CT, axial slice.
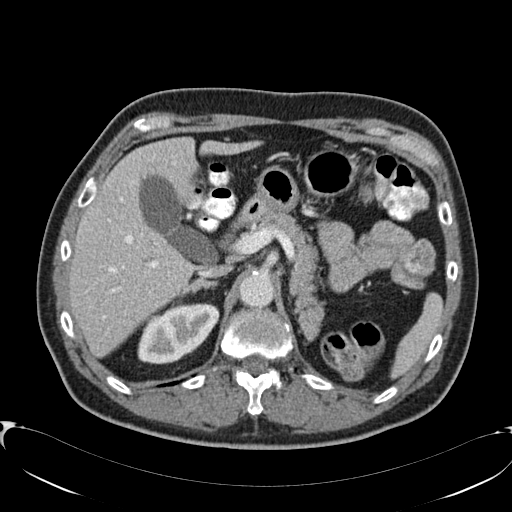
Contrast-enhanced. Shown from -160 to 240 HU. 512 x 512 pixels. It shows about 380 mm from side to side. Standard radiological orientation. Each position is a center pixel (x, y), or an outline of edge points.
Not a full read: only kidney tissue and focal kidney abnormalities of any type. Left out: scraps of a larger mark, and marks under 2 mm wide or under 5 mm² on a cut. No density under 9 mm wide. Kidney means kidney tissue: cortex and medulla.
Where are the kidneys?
Right kidney tissue: outline (192, 304) (209, 304) (219, 312) (219, 319) (212, 328) (207, 338) (193, 351) (177, 360) (167, 363) (154, 363) (141, 360) (139, 356) (139, 345) (148, 324) (154, 318) (168, 311) (183, 306) (190, 306), at the level of its upper third. The left kidney is not seen on this cut.
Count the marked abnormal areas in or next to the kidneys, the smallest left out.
None.
No focal abnormality is marked in the right kidney on this image.